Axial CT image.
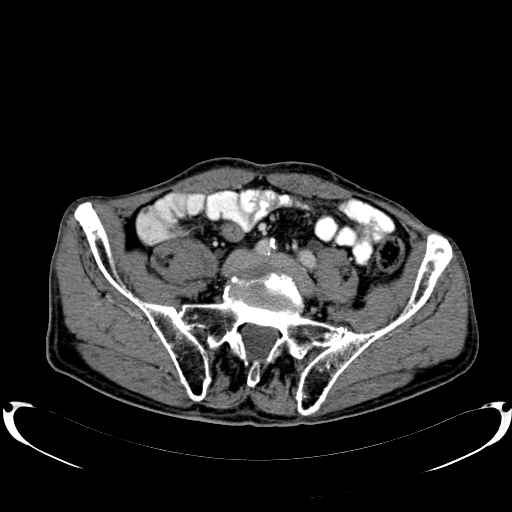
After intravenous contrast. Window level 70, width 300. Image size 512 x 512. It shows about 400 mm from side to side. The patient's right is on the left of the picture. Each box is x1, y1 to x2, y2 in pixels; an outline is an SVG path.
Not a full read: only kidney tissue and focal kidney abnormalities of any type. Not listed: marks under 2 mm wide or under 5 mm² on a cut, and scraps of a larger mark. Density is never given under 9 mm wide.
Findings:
This slice is roughly 5 cm below the level of the kidneys and shows no kidney.